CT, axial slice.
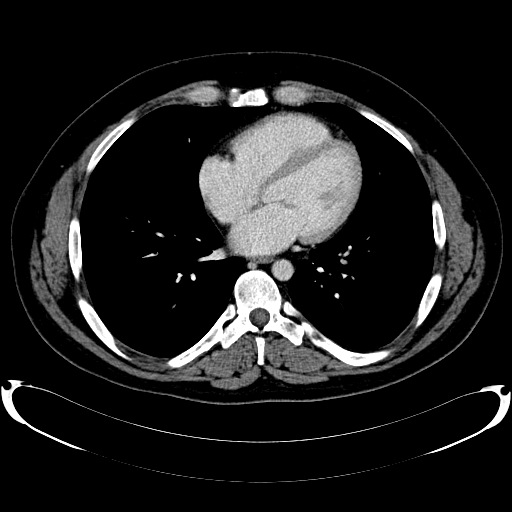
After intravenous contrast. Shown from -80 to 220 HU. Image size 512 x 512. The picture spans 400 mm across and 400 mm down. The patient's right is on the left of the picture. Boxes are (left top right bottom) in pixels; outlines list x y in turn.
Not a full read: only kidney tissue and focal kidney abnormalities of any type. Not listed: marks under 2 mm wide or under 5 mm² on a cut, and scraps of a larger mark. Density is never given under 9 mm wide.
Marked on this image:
No kidney is on this slice, which lies roughly 12 cm above the level of the kidneys.